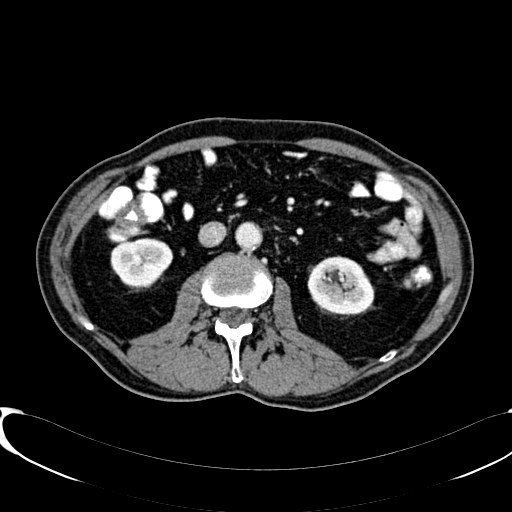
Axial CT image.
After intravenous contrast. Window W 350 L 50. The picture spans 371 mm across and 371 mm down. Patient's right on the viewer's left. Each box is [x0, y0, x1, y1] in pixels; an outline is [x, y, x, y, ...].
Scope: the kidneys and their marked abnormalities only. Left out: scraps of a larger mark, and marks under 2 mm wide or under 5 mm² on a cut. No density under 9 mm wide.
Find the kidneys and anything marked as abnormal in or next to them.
Right kidney tissue: [109, 237, 175, 290]; the slice crosses its lower pole. Left kidney tissue: [305, 255, 376, 317], at the level of its lower pole.
No focal lesion is recorded in either kidney on this cut.